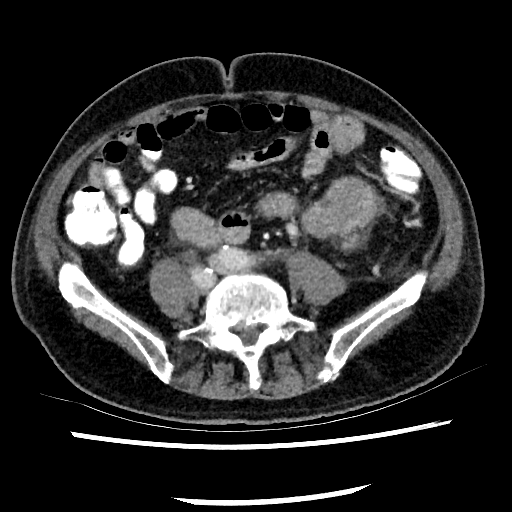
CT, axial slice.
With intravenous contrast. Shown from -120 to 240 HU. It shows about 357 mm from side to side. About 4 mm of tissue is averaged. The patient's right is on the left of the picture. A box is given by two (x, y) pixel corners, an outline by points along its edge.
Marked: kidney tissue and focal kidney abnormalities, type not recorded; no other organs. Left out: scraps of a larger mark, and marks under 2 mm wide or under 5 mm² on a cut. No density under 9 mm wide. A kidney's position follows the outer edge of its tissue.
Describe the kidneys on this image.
The right kidney is not seen on this cut. On the left, this cut meets only the lesion; it joins the kidney tissue on other slices.
The left kidney has a lesion of 57 mm, outline (345, 178) (353, 178) (363, 181) (374, 190) (376, 190) (382, 201) (381, 212) (376, 216) (374, 215) (363, 226) (354, 228) (345, 234) (331, 235) (323, 238) (313, 236) (303, 226) (302, 221) (305, 211) (311, 206) (315, 205) (324, 194) (338, 181); average density 75 HU.